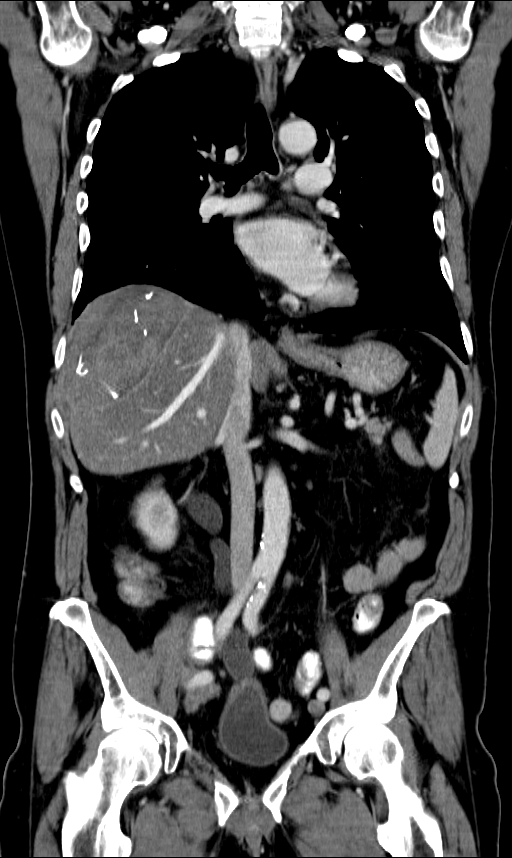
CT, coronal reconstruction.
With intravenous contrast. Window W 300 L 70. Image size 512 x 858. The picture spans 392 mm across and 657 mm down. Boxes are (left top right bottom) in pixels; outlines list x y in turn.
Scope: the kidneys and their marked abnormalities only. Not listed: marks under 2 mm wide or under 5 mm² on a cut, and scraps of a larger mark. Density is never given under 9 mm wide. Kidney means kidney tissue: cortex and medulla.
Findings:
Right kidney (134 489 178 551). No left kidney on this image.
The right kidney shows no marked focal abnormality here.